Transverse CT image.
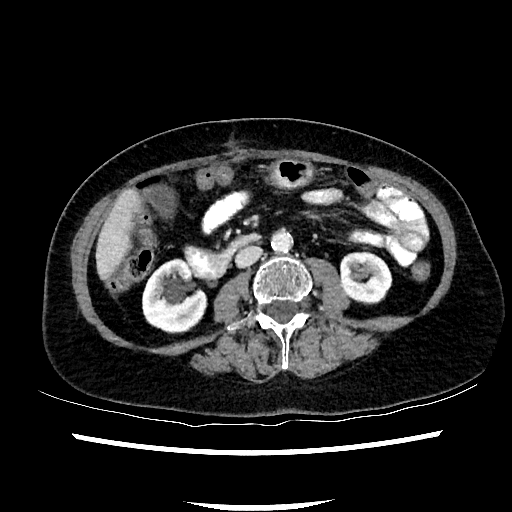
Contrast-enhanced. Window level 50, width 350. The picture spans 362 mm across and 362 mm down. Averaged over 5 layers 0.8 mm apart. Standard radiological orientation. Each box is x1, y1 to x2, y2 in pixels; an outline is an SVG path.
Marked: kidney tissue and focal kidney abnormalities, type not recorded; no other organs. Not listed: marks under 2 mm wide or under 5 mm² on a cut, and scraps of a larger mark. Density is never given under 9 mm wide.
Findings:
Right kidney x1=140 y1=257 x2=208 y2=334. Left kidney x1=339 y1=251 x2=393 y2=304, cut through its lower pole.
No focal abnormality is marked in either kidney on this image.